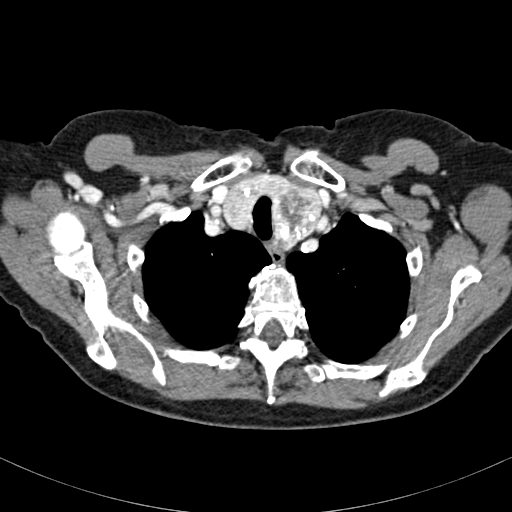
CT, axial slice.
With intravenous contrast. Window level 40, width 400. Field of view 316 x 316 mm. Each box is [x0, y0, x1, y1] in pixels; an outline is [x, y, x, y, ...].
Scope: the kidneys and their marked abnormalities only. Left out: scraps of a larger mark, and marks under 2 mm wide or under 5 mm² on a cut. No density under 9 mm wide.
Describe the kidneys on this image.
The slice lies above the level of the kidneys, by about 17 cm; no kidney tissue is cut.